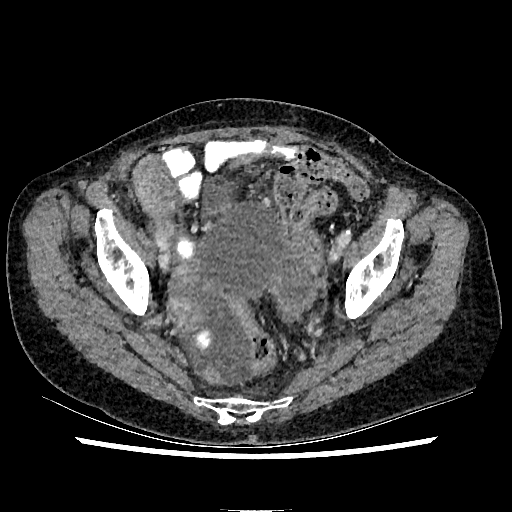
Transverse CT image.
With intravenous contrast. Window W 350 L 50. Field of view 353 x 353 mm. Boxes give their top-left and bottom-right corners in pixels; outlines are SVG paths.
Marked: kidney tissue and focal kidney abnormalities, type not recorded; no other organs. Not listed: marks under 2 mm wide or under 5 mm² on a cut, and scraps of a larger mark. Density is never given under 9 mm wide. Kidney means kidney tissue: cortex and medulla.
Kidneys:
This slice is about 11 cm below the level of the kidneys and shows no kidney.